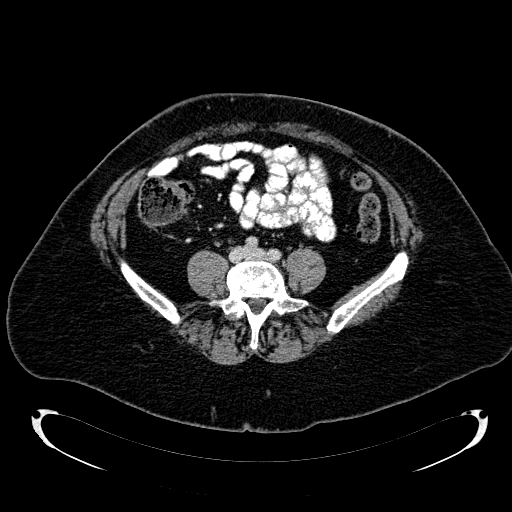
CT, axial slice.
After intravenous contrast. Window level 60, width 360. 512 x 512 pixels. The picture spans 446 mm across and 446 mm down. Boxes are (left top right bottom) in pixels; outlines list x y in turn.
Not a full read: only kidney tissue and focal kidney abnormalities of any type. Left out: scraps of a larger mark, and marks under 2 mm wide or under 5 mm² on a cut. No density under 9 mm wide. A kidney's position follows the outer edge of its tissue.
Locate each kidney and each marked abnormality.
The slice lies below the level of the kidneys, by roughly 3 cm; no kidney tissue is cut.